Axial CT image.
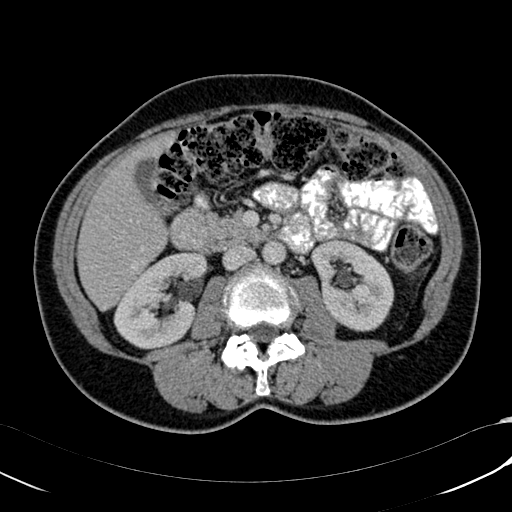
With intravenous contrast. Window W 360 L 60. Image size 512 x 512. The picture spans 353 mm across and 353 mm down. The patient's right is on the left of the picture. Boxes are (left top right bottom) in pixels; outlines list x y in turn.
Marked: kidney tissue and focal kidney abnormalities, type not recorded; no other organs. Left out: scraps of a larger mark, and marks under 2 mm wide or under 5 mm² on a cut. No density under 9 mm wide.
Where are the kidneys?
Right kidney (113 252 207 350), at the level of its interpolar region. Left kidney tissue: (309 238 396 333).
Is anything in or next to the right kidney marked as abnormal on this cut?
No. The right kidney shows no marked lesion here.
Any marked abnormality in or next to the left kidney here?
No. The left kidney shows no marked lesion here.